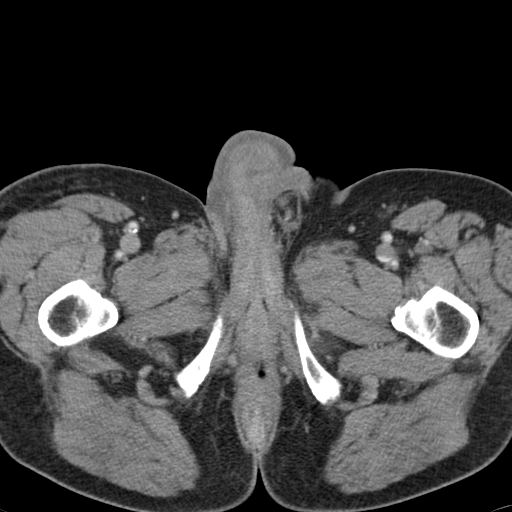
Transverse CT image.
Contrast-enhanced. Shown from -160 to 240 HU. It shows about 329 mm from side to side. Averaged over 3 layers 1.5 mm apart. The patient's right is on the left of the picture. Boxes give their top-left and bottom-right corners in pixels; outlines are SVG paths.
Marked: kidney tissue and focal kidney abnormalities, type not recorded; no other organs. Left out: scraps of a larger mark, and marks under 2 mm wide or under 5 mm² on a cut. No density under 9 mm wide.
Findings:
The slice lies below the level of the kidneys, by roughly 21 cm; no kidney tissue is cut.